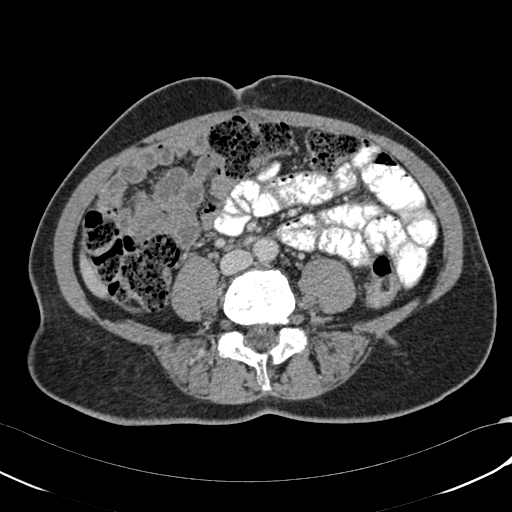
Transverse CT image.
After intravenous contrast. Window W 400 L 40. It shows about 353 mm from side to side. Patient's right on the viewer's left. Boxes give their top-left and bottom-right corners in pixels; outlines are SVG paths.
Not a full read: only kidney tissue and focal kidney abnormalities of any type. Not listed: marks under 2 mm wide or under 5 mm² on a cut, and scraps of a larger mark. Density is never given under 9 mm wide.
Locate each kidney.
The slice lies below the level of the kidneys, by less than 3 cm; no kidney tissue is cut.
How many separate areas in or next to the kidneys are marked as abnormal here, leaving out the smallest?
None.